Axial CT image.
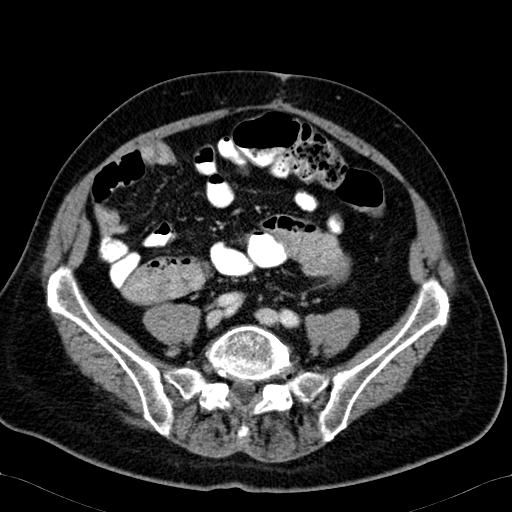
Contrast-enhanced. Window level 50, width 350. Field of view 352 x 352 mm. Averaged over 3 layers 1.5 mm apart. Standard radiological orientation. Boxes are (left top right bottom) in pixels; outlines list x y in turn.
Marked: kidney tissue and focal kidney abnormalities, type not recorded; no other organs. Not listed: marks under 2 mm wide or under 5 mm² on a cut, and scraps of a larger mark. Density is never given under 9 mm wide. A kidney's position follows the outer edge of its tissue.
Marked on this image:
The slice lies below the level of the kidney, by roughly 5 cm; no kidney tissue is cut.